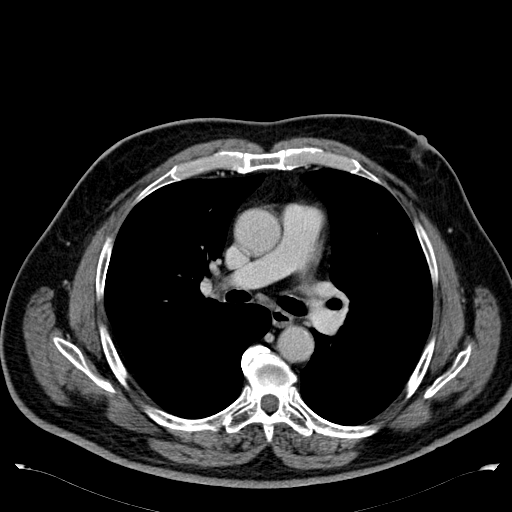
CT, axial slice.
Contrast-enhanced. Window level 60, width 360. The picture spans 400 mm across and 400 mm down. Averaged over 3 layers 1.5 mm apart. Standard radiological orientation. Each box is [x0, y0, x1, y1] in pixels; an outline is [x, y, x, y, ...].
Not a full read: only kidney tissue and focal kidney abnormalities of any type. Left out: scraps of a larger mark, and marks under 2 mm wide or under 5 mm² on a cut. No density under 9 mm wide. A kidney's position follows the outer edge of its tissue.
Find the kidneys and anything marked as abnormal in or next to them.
The slice lies above the level of the kidneys, by about 15 cm; no kidney tissue is cut.